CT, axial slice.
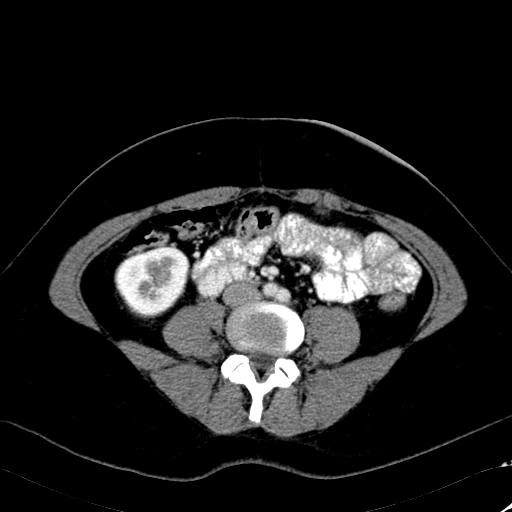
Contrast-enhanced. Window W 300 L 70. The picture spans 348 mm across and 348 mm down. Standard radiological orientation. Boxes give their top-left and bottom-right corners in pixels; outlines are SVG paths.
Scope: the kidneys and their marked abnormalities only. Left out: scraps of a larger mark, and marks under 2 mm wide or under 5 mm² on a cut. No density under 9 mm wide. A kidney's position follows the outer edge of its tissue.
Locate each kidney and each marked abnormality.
Right kidney x1=115 y1=245 x2=190 y2=319; the slice crosses its lower pole. The left kidney is not seen on this cut.
The right kidney shows no marked abnormality here.